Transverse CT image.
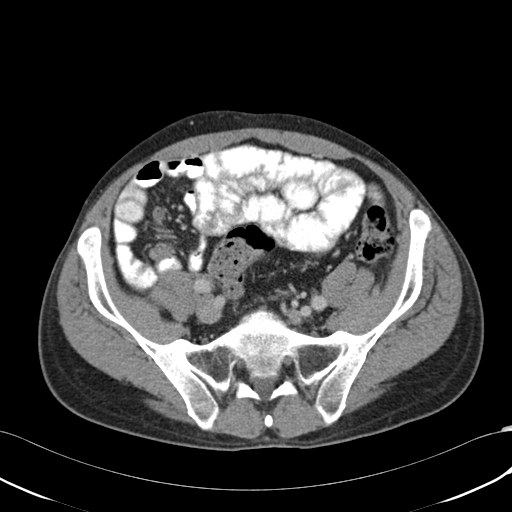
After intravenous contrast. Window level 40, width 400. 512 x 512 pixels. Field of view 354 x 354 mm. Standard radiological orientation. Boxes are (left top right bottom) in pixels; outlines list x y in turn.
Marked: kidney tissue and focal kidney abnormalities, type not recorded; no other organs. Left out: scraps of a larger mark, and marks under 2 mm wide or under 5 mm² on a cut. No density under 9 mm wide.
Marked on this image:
The slice lies below the level of the kidneys, by roughly 7 cm; no kidney tissue is cut.